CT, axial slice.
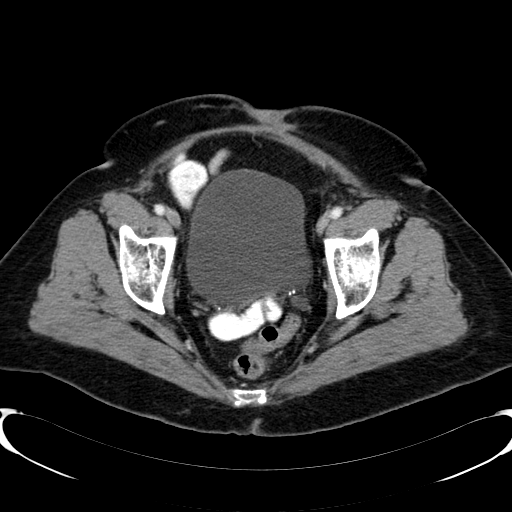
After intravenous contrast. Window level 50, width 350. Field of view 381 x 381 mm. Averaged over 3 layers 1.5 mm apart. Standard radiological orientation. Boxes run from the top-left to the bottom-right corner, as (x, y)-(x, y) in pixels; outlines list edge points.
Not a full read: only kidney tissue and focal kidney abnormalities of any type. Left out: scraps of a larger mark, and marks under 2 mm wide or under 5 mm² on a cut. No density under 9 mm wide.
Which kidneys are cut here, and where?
This slice is about 14 cm below the level of the kidneys and shows no kidney.
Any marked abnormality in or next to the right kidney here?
No.
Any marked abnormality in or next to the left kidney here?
No.